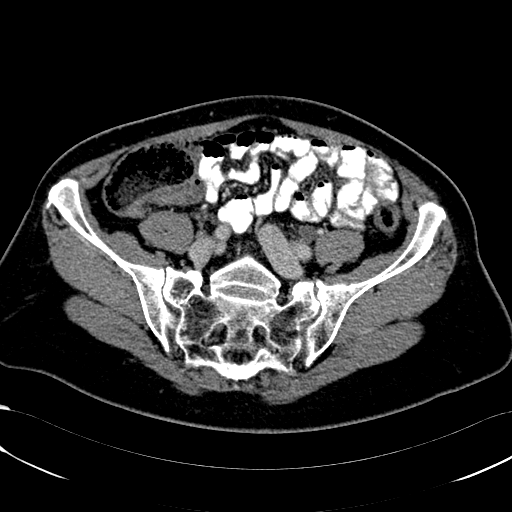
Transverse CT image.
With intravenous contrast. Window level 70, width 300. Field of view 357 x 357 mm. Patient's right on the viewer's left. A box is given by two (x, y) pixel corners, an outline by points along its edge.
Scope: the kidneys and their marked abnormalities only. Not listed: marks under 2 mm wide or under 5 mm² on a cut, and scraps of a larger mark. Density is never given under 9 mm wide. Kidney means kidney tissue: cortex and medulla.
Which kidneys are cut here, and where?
This slice is about 4 cm below the level of the kidneys and shows no kidney.
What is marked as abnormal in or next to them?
None.